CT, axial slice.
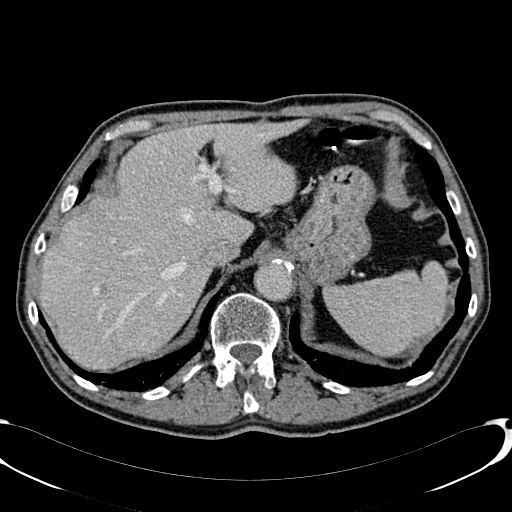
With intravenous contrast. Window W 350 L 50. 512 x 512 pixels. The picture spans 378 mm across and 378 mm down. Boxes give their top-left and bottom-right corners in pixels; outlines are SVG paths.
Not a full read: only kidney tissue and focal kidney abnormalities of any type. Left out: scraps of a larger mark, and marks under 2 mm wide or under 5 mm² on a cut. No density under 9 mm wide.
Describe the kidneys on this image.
The slice lies above the level of the kidneys, by less than 3 cm; no kidney tissue is cut.